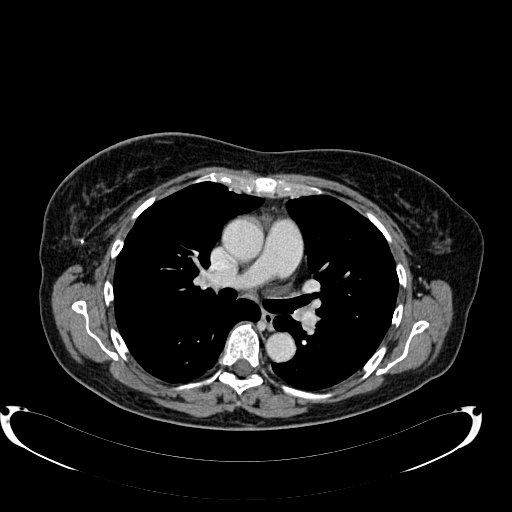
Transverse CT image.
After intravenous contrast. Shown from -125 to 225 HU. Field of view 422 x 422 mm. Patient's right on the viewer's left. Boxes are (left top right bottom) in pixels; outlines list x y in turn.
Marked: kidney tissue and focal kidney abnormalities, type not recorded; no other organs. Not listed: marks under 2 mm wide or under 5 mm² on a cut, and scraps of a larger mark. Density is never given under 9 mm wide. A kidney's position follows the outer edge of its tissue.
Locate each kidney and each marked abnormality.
The slice lies above the level of the kidneys, by about 13 cm; no kidney tissue is cut.